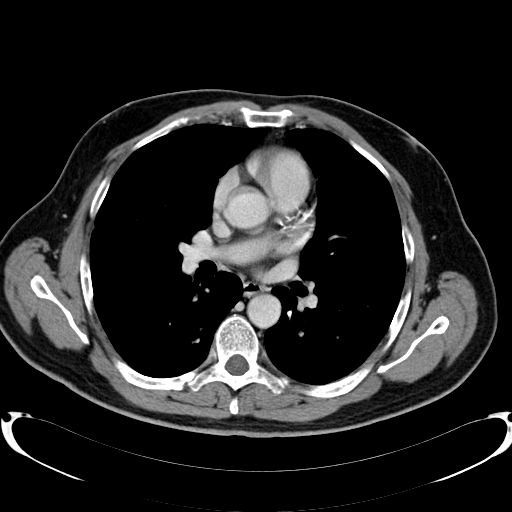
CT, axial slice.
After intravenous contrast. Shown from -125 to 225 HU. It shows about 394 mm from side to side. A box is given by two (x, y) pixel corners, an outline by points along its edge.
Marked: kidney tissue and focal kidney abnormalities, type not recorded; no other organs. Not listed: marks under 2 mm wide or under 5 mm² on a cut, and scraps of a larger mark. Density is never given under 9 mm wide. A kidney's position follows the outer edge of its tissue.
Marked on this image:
This slice is roughly 13 cm above the level of the kidneys and shows no kidney.